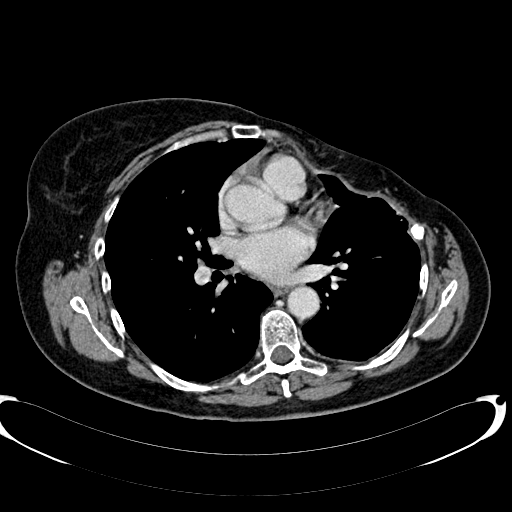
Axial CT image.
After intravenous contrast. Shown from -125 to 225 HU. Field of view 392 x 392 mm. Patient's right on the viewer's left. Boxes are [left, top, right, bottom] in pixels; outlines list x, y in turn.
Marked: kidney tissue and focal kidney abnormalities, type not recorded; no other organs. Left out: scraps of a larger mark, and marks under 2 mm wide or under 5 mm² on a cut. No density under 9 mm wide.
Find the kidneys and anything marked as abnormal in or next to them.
No kidney is on this slice, which lies about 13 cm above the level of the kidneys.